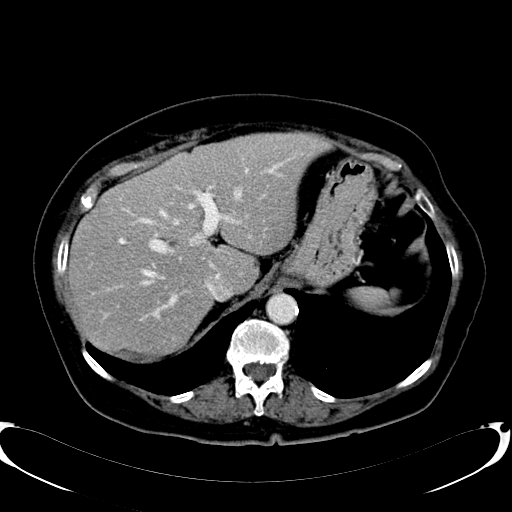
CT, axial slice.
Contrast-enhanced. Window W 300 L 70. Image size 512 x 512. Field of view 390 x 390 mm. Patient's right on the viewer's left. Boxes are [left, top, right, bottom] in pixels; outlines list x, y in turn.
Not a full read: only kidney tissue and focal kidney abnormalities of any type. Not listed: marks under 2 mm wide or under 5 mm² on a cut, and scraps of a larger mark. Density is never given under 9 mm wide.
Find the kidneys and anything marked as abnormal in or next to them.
This slice is less than 3 cm above the level of the kidney and shows no kidney.